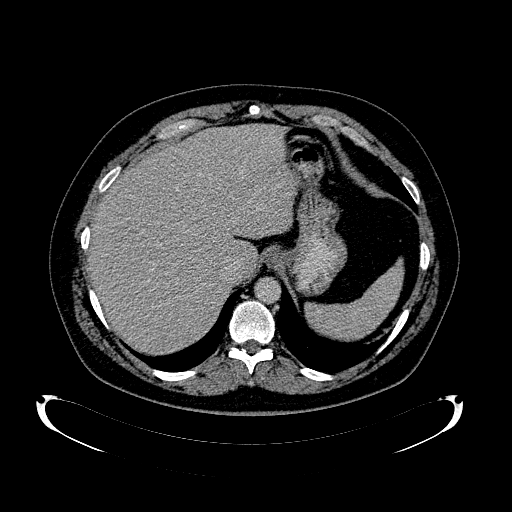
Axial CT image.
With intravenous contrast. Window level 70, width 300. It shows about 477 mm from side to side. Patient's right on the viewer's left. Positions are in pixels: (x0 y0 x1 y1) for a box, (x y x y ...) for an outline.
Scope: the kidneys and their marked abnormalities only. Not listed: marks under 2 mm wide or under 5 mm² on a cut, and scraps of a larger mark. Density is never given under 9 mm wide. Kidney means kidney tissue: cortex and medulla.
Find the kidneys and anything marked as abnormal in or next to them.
The slice lies above the level of the kidneys, by roughly 4 cm; no kidney tissue is cut.